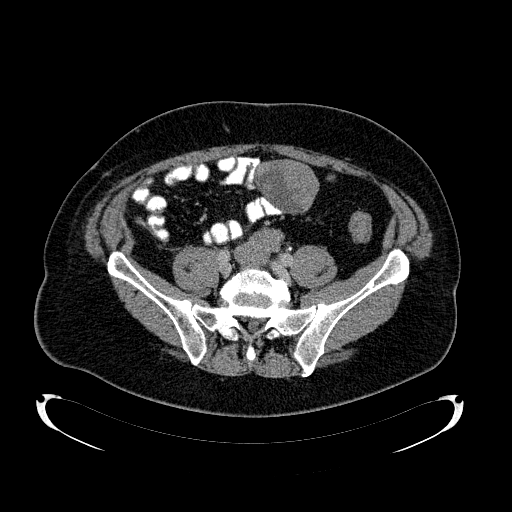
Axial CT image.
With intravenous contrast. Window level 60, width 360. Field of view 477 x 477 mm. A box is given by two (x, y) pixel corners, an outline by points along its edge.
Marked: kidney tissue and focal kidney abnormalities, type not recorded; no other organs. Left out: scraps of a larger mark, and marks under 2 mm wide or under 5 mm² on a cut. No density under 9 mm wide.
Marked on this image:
No kidney is on this slice, which lies about 9 cm below the level of the kidneys.